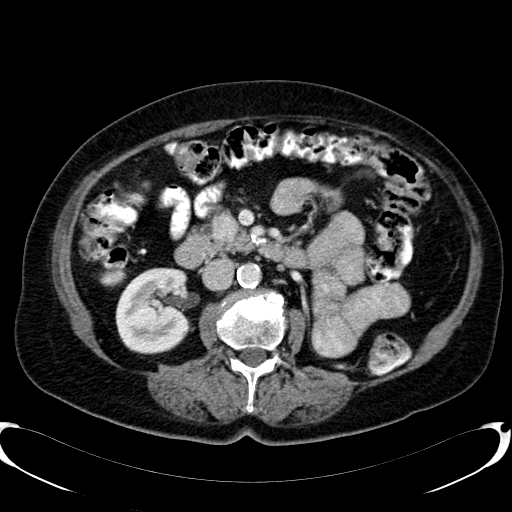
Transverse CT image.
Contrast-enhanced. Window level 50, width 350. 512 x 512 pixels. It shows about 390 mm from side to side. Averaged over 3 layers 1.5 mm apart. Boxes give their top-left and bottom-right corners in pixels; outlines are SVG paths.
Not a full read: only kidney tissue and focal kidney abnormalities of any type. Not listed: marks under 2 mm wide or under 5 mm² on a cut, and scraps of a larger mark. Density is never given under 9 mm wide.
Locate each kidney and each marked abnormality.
The right renal parenchyma is at x1=114 y1=267 x2=191 y2=355, at the level of its interpolar region. There is no left kidney.